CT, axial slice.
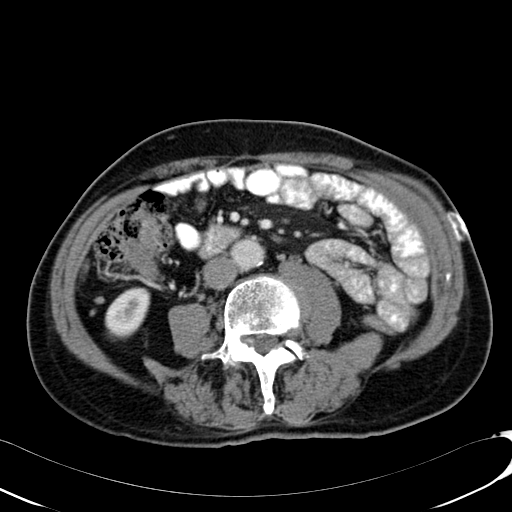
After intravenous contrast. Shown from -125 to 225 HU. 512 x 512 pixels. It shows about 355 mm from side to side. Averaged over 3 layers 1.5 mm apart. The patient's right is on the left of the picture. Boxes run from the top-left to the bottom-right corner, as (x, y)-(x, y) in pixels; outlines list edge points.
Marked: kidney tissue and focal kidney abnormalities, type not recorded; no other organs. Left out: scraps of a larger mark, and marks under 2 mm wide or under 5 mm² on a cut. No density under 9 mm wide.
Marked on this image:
Right kidney tissue: (105, 288)-(151, 338), at the level of its lower pole. The left kidney is not seen on this cut.
No focal lesion is recorded in the right kidney on this cut.